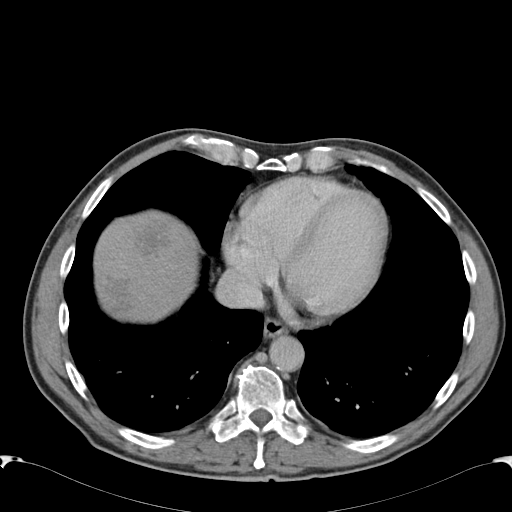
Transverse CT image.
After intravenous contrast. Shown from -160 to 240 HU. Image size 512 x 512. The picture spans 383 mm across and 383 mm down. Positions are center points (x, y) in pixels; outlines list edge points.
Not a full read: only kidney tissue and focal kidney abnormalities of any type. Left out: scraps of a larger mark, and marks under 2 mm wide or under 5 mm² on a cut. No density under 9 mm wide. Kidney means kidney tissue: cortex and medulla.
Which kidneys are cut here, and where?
The slice lies above the level of the kidneys, by about 6 cm; no kidney tissue is cut.
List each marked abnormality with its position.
None.